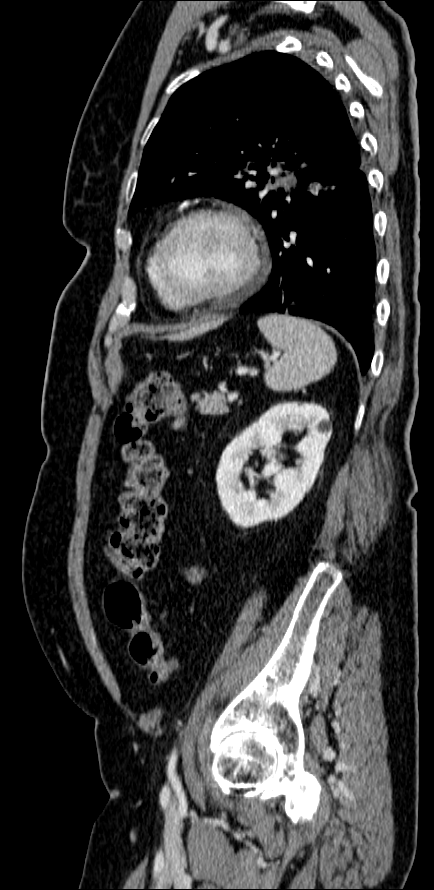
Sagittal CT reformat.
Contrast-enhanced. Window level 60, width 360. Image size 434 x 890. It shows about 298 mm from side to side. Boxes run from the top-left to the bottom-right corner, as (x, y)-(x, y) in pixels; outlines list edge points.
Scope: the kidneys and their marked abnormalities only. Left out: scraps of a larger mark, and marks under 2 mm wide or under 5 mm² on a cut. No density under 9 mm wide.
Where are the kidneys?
Left kidney tissue: outline (275, 404) (298, 404) (300, 406) (302, 406) (304, 404) (319, 404) (325, 408) (329, 414) (330, 421) (325, 421) (324, 419) (318, 425) (317, 428) (320, 432) (323, 434) (331, 430) (331, 439) (325, 451) (324, 462) (319, 470) (316, 480) (297, 506) (292, 511) (279, 519) (269, 519) (260, 524) (251, 526) (249, 528) (243, 528) (230, 519) (219, 498) (216, 485) (216, 475) (217, 467) (221, 457) (220, 454) (239, 432) (253, 423) (264, 412).
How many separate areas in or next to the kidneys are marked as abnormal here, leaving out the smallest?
Two.
Left renal lesion, at (297, 400)-(305, 407); under 5 mm on this cut.
10 x 10 mm lesion of the left kidney, posterior upper pole, at (316, 418)-(332, 435); about 0 HU inside, lower than the kidney tissue beside it (about 170 HU).